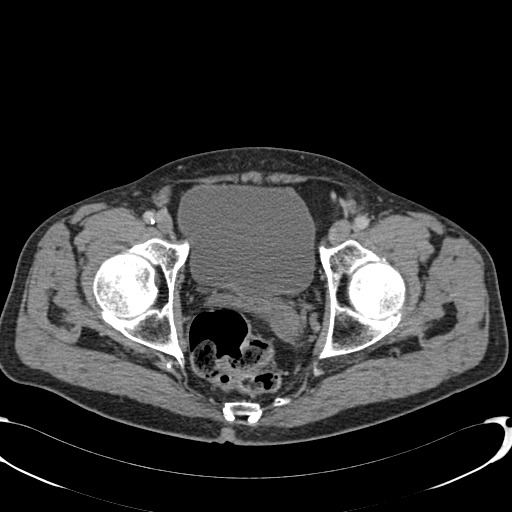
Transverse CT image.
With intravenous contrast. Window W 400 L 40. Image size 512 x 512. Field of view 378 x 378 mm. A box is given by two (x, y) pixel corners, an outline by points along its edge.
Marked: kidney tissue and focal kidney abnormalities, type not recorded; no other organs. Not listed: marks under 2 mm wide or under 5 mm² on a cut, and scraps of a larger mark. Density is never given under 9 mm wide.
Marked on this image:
The slice lies below the level of the kidneys, by roughly 13 cm; no kidney tissue is cut.